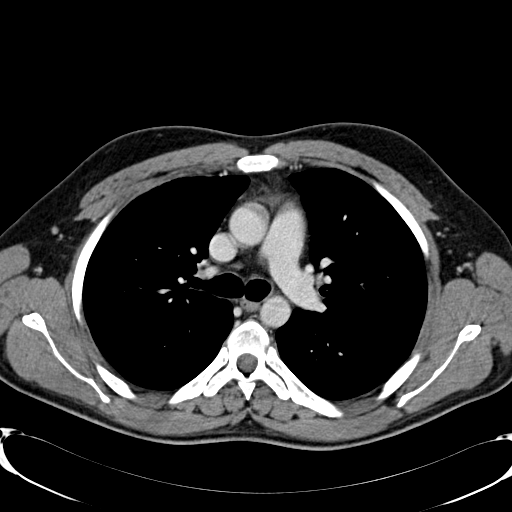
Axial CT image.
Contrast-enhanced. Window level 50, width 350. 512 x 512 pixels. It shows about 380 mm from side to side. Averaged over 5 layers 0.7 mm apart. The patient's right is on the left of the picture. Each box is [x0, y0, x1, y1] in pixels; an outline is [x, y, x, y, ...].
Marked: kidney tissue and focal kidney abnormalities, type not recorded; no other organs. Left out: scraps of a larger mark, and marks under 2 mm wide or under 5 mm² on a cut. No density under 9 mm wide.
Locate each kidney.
The slice lies above the level of the kidneys, by roughly 15 cm; no kidney tissue is cut.
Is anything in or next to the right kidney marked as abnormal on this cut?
No.
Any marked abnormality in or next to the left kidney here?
No.